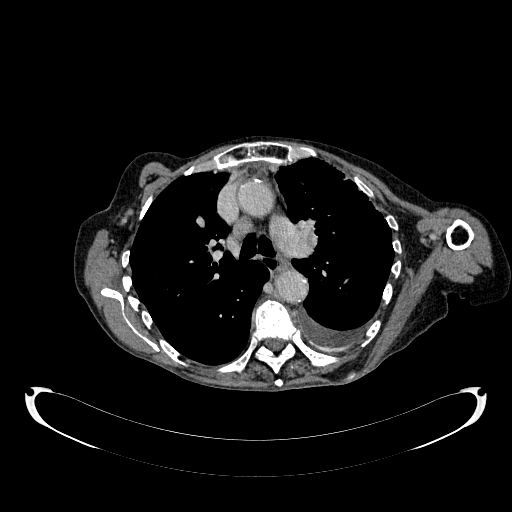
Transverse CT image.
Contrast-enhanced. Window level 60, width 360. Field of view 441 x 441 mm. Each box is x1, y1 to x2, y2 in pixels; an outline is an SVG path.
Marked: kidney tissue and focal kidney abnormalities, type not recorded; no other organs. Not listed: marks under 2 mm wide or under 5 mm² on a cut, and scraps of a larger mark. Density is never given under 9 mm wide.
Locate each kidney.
This slice is about 14 cm above the level of the kidneys and shows no kidney.
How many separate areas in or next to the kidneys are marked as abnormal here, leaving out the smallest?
None.